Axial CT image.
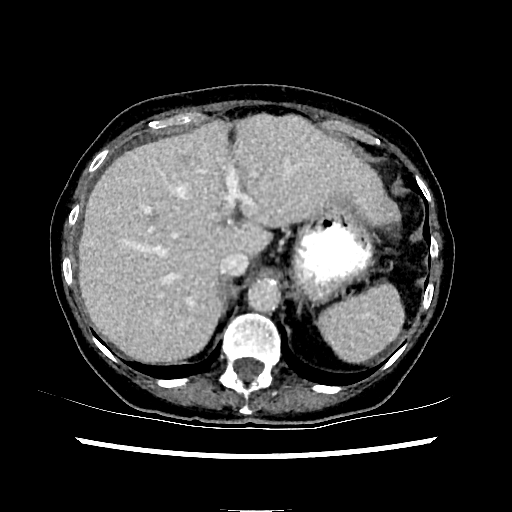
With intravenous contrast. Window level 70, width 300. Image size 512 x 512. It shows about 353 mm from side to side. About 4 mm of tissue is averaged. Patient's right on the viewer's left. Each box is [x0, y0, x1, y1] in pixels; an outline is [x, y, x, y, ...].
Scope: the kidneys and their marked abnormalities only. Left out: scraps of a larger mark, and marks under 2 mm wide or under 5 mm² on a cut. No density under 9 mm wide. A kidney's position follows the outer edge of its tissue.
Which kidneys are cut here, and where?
The slice lies above the level of the kidneys, by less than 3 cm; no kidney tissue is cut.
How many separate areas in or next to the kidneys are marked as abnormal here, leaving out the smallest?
None.